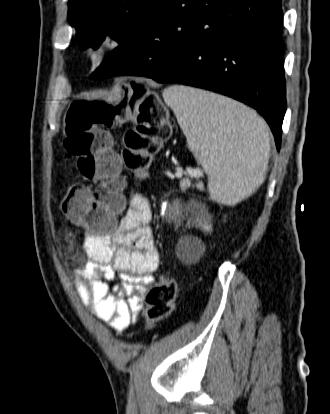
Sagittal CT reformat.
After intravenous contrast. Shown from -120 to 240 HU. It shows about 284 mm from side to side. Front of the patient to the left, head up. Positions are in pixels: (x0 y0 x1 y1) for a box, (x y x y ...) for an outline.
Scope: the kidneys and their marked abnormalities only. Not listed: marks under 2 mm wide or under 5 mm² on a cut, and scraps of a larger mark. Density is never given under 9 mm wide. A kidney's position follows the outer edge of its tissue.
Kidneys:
Left kidney tissue: in two parts, (161 209 183 227) and outline (196 218 210 219 213 222 215 229 214 230 201 230 198 226 196 226 193 223).
- 18 mm lesion of the left kidney, at (163 199 183 219); attenuation near 45 HU.
- The left kidney has a lesion of 28 mm, lower pole, at (175 234 206 267); about 15 HU inside, near water density.